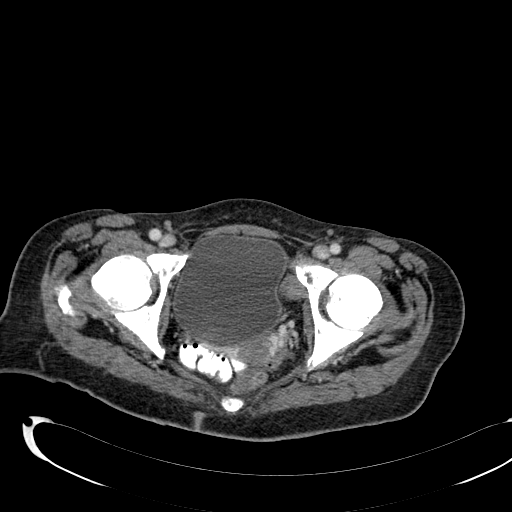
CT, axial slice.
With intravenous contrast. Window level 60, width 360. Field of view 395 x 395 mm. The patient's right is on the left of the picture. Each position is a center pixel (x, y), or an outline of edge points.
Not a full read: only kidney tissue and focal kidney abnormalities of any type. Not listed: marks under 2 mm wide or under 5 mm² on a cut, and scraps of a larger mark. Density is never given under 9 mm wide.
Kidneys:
The slice lies below the level of the kidneys, by about 14 cm; no kidney tissue is cut.